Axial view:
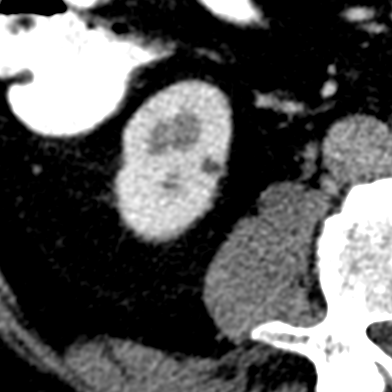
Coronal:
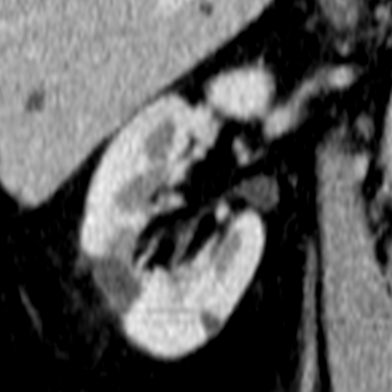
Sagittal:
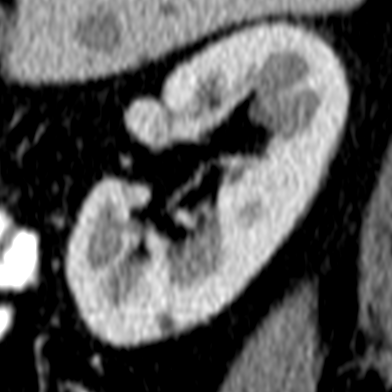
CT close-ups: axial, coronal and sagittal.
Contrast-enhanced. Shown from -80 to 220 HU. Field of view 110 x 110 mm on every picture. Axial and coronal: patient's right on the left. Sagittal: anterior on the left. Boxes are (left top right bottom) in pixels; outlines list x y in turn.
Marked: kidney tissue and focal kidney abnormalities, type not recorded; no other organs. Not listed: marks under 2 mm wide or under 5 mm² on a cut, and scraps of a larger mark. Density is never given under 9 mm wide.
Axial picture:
The right renal parenchyma is at (117 77 238 241), at the level of its lower third.
- The right kidney has a focal lesion of 6 x 5 mm, medial part, at (200 157 222 174).
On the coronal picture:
Right kidney tissue: outline (250 70 256 70 266 77 268 94 265 105 258 114 250 117 228 115 213 107 205 111 197 119 187 145 186 168 178 182 166 194 158 196 155 200 156 210 150 216 139 239 138 253 150 271 163 276 171 275 181 267 190 265 213 236 223 231 235 214 252 212 257 215 261 229 261 249 258 264 251 273 245 290 239 296 236 307 225 320 221 322 211 314 204 314 201 317 209 339 198 351 192 352 181 361 159 361 146 352 139 350 121 327 121 316 133 303 141 289 132 273 130 263 117 255 103 255 89 263 83 255 81 231 91 185 106 151 127 122 145 107 170 95 181 96 193 106 207 106 216 81 232 73 242 73).
Focal lesion of the right kidney, lateral lower third, 18 x 11 mm, at (91 253 143 316).
Focal lesion of the right kidney, medial lower third, 7 x 5 mm, at (198 312 221 337).
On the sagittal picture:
The right renal parenchyma is at (62 21 351 354).
The right kidney has a focal lesion of 7 x 5 mm, lower third, at (156 312 176 337).
The focal lesion at (200 157 222 174) (axial), (198 312 221 337) (coronal) and (156 312 176 337) (sagittal) is one and the same: right kidney, medial lower third, transverse 5 mm, AP 5 mm, craniocaudal 6 mm.